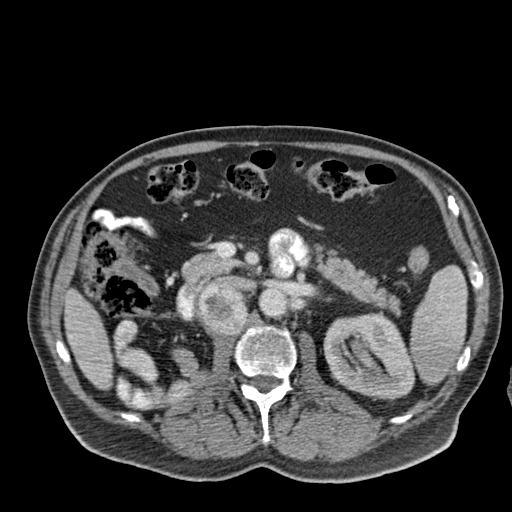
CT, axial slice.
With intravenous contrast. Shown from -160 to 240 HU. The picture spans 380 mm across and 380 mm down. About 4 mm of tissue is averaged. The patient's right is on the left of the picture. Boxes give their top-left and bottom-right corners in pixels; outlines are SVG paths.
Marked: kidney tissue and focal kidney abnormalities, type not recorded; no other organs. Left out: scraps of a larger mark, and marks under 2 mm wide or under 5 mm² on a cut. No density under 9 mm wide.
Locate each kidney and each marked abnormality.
Right kidney tissue: x1=198 y1=281 x2=250 y2=337, as outlined; it is close to the midline and possibly not kidney. The left renal parenchyma is at x1=323 y1=313 x2=417 y2=401.
No abnormality is recorded in either kidney on this cut.